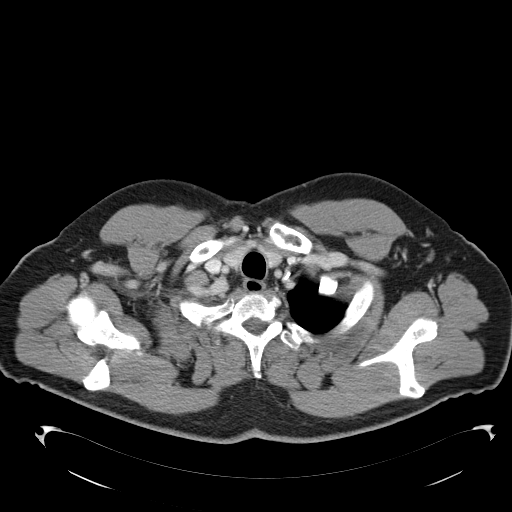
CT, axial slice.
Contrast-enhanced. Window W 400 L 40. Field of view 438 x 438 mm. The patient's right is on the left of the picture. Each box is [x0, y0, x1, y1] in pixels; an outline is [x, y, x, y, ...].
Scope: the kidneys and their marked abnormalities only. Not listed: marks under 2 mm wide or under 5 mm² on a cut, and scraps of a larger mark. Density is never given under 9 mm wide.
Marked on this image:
This slice is roughly 27 cm above the level of the kidneys and shows no kidney.